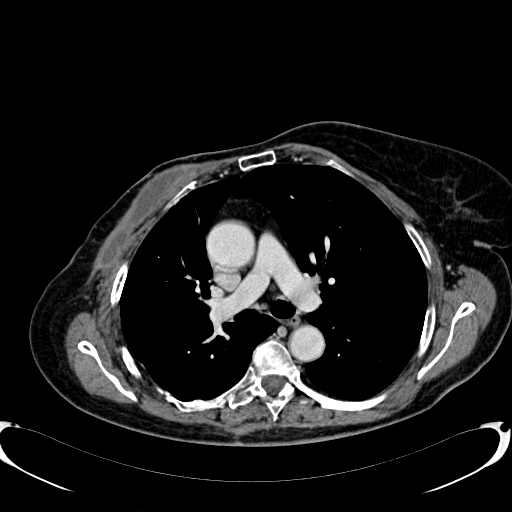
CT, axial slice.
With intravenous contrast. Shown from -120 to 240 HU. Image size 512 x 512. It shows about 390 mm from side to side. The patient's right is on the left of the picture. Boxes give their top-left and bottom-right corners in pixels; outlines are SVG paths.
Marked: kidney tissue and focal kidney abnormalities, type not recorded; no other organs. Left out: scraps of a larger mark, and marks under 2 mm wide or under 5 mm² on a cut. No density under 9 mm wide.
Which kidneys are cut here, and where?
No kidney is on this slice, which lies about 17 cm above the level of the kidney.
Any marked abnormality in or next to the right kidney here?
No.
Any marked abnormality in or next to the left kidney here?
No.